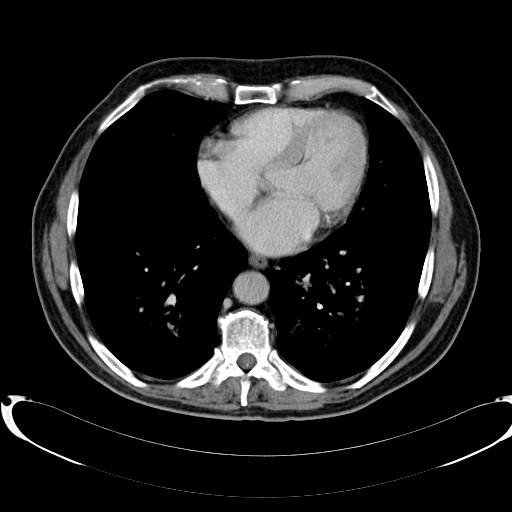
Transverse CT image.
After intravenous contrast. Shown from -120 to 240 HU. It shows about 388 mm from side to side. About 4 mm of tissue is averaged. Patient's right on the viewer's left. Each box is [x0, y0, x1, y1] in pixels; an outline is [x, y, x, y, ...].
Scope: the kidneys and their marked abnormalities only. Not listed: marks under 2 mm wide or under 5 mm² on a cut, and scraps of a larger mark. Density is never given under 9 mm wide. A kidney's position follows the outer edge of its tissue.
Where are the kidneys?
The slice lies above the level of the kidneys, by about 12 cm; no kidney tissue is cut.
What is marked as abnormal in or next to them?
None.